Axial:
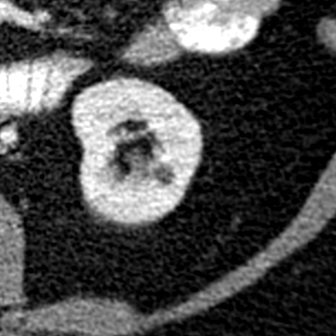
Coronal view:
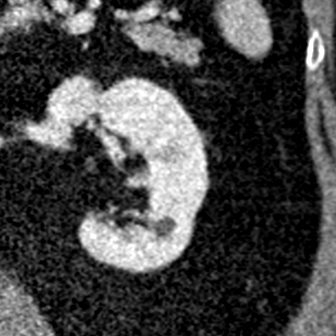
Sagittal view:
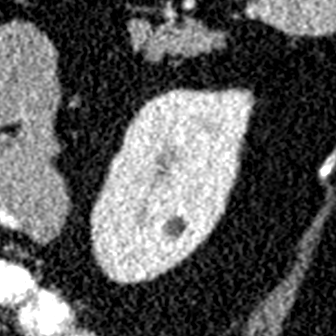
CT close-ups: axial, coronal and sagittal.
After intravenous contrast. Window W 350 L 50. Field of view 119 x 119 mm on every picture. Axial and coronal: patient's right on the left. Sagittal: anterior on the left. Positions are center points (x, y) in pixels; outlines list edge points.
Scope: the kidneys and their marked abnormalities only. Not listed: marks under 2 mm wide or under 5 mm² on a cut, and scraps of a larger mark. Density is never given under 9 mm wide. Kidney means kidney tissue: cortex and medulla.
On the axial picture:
Left kidney tissue: outline (127, 79) (143, 80) (153, 86) (160, 87) (167, 91) (169, 95) (178, 102) (181, 102) (181, 104) (199, 123) (202, 135) (202, 156) (199, 165) (194, 172) (191, 183) (184, 193) (183, 199) (162, 218) (149, 222) (146, 225) (117, 225) (115, 221) (102, 219) (97, 216) (86, 204) (81, 185) (81, 173) (84, 162) (83, 141) (79, 138) (73, 126) (73, 106) (84, 89) (101, 84) (106, 80), cut through its lower pole.
8 x 7 mm abnormality of the left kidney, posterolateral part, at center (165, 175).
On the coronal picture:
Left kidney tissue: outline (71, 80) (83, 80) (89, 82) (99, 92) (108, 90) (115, 84) (125, 80) (143, 80) (159, 85) (182, 105) (187, 116) (193, 122) (200, 135) (205, 153) (207, 173) (207, 189) (205, 197) (201, 208) (196, 215) (191, 238) (183, 253) (178, 258) (161, 268) (142, 273) (114, 268) (94, 258) (82, 242) (81, 226) (90, 216) (111, 222) (119, 228) (138, 227) (146, 222) (147, 189) (145, 186) (145, 179) (150, 170) (143, 154) (135, 150) (129, 141) (106, 126) (98, 116) (93, 115) (85, 121) (77, 124) (61, 124) (50, 120) (49, 105) (54, 92) (62, 84).
Abnormality of the left kidney, lower pole, 8 x 7 mm, outline (165, 216) (171, 217) (175, 221) (176, 224) (173, 234) (166, 239) (161, 239) (156, 235) (155, 229) (157, 222) (162, 217).
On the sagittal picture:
Left kidney tissue: outline (173, 91) (236, 91) (249, 98) (251, 107) (247, 127) (242, 138) (236, 178) (230, 190) (224, 212) (208, 237) (186, 259) (153, 279) (121, 284) (111, 279) (107, 271) (100, 265) (92, 234) (92, 216) (101, 190) (107, 180) (111, 165) (117, 157) (130, 125) (148, 103).
8 x 7 mm abnormality of the left kidney, posterior lower pole, outline (175, 216) (182, 217) (185, 220) (186, 228) (179, 238) (171, 238) (167, 235) (165, 231) (165, 225) (171, 217).
Axial center (165, 175), coronal center (165, 227) and sagittal center (175, 227) show the same abnormality: left kidney, posterolateral lower pole, 7 x 7 x 8 mm (transverse x AP x craniocaudal).